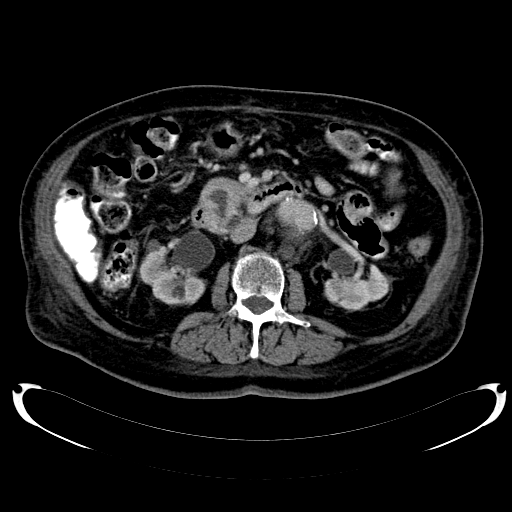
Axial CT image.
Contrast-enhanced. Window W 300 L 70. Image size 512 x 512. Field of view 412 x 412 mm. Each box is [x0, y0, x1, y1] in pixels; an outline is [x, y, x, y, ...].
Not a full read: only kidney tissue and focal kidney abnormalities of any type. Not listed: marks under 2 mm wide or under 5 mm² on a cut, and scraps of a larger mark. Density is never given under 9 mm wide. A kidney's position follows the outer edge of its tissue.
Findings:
Right kidney tissue: outline [163, 246, 167, 248, 167, 253, 164, 257, 163, 264, 167, 267, 168, 270, 180, 279, 183, 279, 186, 276, 193, 276, 204, 282, 204, 292, 200, 298, 195, 302, 189, 304, 184, 303, 181, 305, 165, 303, 154, 296, 153, 288, 144, 282, 142, 274, 140, 279, 140, 267, 145, 257, 150, 253, 157, 251]; the slice crosses its mid portion. The left renal parenchyma is at [322, 263, 391, 313]; the slice crosses its mid portion.
[{"finding": "abnormality", "kidney": "right", "site": "anterior part", "size": "1.5 x 1.1 cm", "density": "mean about 30 HU, lower than the kidney tissue beside it (about 105 HU)", "location": "[144, 238, 164, 256]"},
{"finding": "abnormality", "kidney": "right", "site": "posteromedial part", "size": "1.4 x 1.2 cm", "density": "about 5 HU inside, hypodense to the adjacent parenchyma (85 HU)", "location": "[170, 284, 187, 301]"},
{"finding": "abnormality", "kidney": "left", "site": "posteromedial part", "size": "0.5 x 0.3 cm", "location": "[336, 296, 344, 302]"},
{"finding": "abnormality", "kidney": "left", "site": "lateral part", "size": "0.7 x 0.6 cm", "location": "[384, 275, 394, 284]"}]